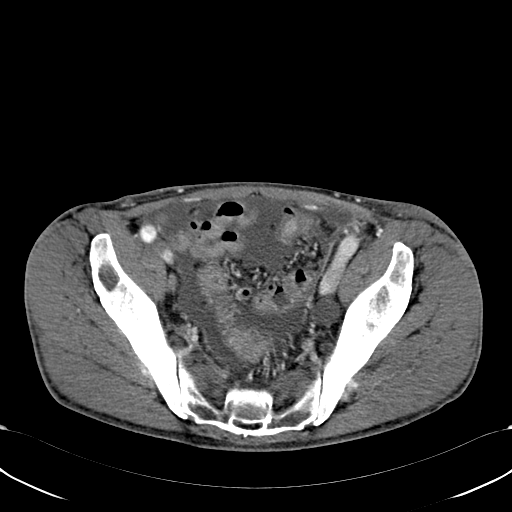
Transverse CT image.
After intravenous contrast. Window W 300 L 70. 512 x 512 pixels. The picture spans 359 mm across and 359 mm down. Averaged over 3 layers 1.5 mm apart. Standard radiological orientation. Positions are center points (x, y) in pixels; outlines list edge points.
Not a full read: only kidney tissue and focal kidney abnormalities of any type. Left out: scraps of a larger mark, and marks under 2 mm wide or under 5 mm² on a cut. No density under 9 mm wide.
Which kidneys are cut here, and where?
This slice is roughly 10 cm below the level of the kidney and shows no kidney.
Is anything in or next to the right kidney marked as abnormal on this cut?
No.
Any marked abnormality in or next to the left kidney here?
No.